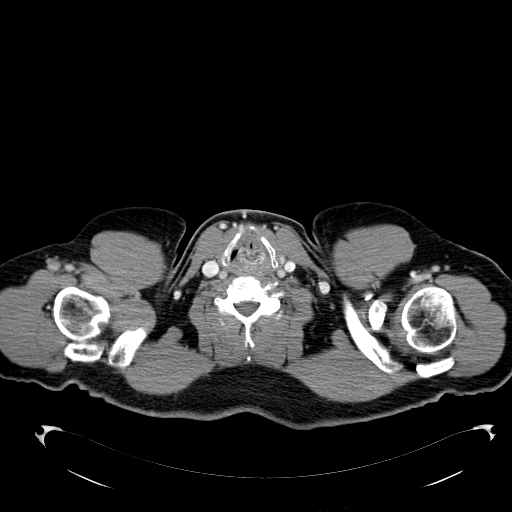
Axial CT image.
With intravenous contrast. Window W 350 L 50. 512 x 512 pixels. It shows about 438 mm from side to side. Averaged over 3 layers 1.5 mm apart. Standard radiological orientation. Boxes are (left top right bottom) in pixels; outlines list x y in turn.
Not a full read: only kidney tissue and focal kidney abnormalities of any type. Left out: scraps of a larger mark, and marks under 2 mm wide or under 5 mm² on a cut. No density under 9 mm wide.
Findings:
No kidney is on this slice, which lies about 31 cm above the level of the kidneys.